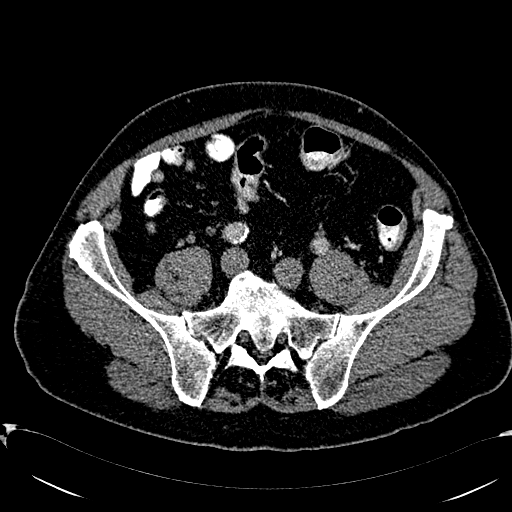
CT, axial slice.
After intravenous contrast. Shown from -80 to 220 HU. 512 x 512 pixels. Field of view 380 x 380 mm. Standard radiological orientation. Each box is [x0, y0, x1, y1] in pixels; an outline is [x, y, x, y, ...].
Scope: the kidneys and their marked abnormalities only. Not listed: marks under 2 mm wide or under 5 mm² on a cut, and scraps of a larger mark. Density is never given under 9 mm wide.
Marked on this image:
No kidney is on this slice, which lies about 8 cm below the level of the kidney.